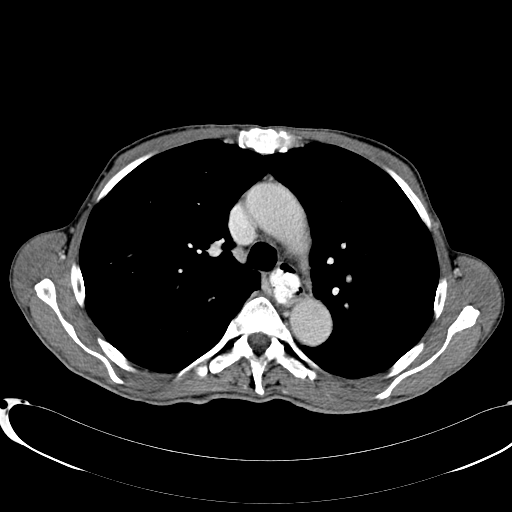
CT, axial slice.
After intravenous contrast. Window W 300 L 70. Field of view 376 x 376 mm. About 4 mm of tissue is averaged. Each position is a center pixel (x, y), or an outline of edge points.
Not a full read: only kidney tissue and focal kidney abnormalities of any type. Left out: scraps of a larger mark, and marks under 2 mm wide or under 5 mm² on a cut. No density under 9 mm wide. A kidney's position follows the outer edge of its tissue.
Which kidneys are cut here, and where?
No kidney is on this slice, which lies roughly 17 cm above the level of the kidneys.
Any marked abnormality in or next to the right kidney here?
No.
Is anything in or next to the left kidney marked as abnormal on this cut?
No.